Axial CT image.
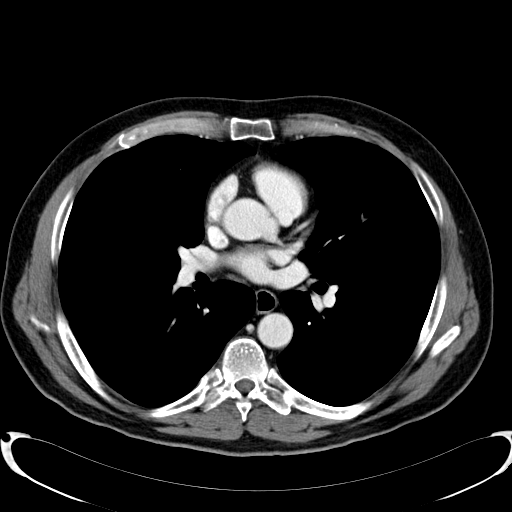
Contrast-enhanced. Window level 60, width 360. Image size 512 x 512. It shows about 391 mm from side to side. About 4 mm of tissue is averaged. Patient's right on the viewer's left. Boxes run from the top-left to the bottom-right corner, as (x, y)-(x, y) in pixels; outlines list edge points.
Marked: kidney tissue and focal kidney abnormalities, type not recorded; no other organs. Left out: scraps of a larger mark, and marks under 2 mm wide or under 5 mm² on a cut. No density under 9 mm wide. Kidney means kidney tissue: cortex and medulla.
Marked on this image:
The slice lies above the level of the kidney, by roughly 16 cm; no kidney tissue is cut.